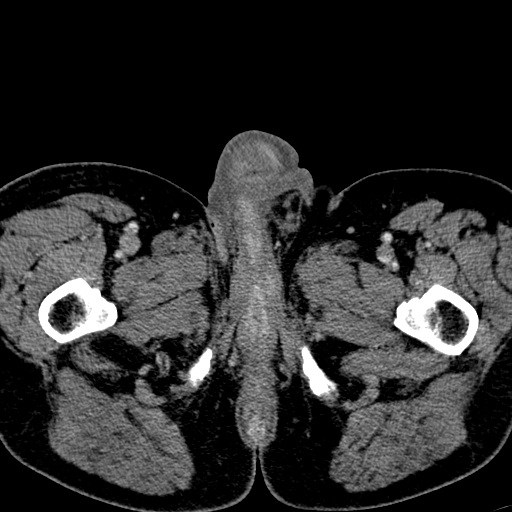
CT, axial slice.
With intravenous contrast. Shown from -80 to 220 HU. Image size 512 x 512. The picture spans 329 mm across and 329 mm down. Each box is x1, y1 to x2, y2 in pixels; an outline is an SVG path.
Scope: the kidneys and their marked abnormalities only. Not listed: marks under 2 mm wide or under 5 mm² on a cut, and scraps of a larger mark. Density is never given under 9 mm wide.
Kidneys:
No kidney is on this slice, which lies about 22 cm below the level of the kidneys.